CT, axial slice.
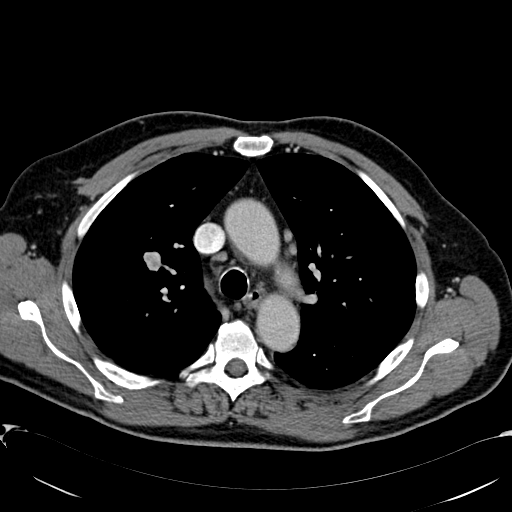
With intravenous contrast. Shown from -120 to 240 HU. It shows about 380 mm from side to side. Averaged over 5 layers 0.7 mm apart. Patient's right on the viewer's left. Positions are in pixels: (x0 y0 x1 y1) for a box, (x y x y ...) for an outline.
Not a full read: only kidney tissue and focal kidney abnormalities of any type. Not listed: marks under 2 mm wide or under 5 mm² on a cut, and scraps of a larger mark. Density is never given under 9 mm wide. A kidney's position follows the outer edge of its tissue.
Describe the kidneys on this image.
The slice lies above the level of the kidney, by roughly 20 cm; no kidney tissue is cut.